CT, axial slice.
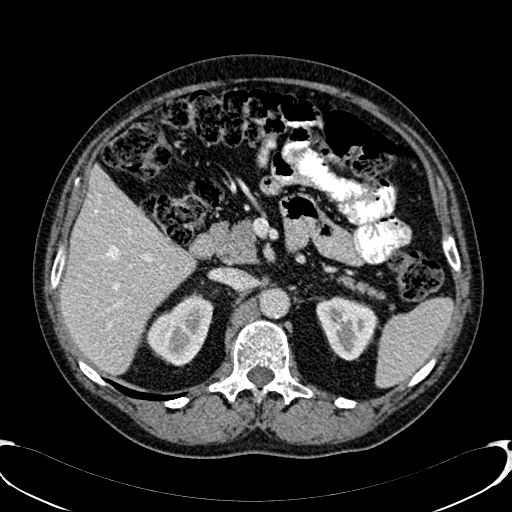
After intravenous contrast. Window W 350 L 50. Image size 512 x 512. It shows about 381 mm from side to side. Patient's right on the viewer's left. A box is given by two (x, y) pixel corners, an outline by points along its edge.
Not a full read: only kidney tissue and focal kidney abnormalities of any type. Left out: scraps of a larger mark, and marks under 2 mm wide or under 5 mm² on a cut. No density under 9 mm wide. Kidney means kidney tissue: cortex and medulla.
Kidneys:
The right renal parenchyma is at (147, 295)-(215, 368); the slice crosses its upper pole. Left kidney (315, 296)-(378, 363), at the level of its upper pole.
No focal abnormality is marked in either kidney on this image.